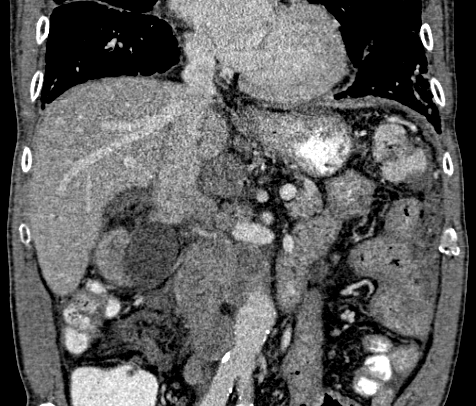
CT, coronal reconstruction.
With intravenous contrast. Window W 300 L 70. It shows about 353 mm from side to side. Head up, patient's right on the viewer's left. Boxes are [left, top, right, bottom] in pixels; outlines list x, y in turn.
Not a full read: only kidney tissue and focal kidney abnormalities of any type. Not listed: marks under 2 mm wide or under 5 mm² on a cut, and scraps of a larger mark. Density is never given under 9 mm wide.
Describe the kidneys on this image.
The right renal parenchyma is at [93, 224, 131, 290]. No left kidney on this image.
The right kidney shows no marked abnormality here.